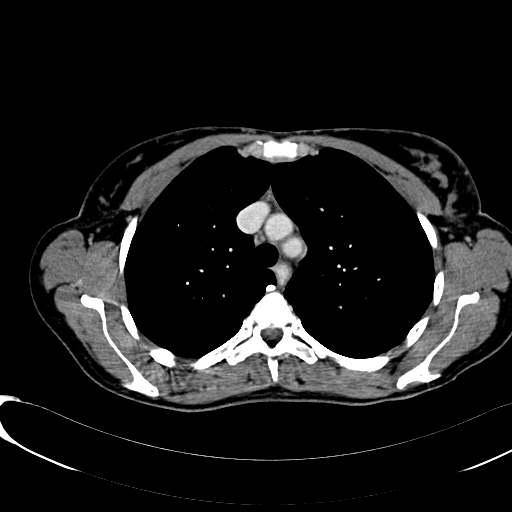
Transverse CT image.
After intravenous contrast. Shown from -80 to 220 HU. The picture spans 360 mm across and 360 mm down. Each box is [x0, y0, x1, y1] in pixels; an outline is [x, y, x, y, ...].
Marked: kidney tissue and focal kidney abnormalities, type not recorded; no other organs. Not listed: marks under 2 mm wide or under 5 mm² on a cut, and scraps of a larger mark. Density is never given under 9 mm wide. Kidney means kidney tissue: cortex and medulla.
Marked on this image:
The slice lies above the level of the kidneys, by about 18 cm; no kidney tissue is cut.